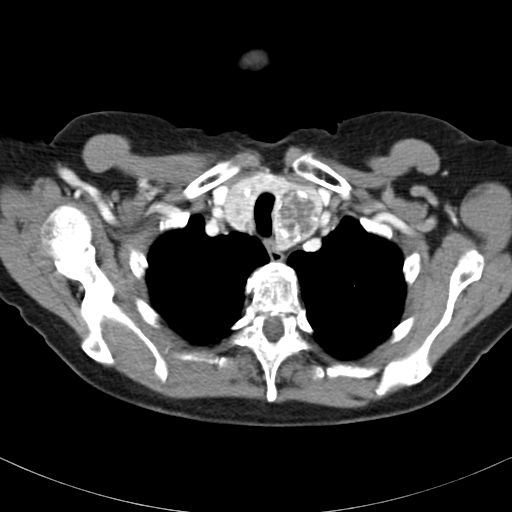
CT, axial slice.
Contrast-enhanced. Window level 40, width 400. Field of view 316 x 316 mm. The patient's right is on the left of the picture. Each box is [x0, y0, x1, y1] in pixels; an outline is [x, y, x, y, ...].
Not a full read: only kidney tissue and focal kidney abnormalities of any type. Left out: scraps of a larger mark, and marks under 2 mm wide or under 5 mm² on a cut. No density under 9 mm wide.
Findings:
This slice is roughly 17 cm above the level of the kidneys and shows no kidney.